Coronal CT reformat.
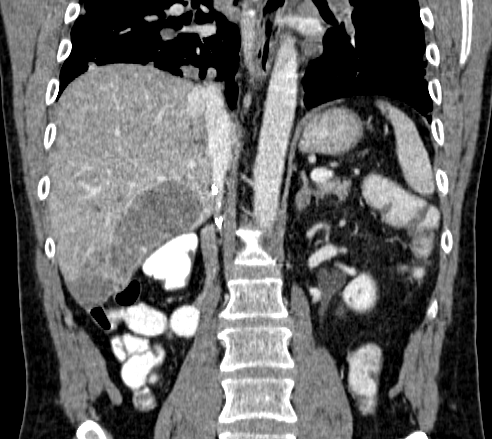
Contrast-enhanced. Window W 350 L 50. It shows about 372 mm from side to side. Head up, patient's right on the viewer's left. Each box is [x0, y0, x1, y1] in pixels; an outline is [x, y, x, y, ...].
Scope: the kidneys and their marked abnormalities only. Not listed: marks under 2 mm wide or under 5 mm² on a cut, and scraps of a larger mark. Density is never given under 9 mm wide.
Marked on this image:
The right kidney is not seen on this cut. Left kidney tissue: outline [360, 274, 370, 274, 376, 282, 377, 286, 376, 303, 371, 310, 364, 313, 352, 309, 344, 301, 343, 298, 345, 288].
| Finding and side | Description | Size on this cut | Attenuation | Position |
|---|---|---|---|---|
| abnormality, left kidney | smaller than 5 mm in this plane | - | - | [347, 297, 353, 302] |
| abnormality, left kidney | smaller than 5 mm in this plane | - | - | [357, 287, 362, 294] |